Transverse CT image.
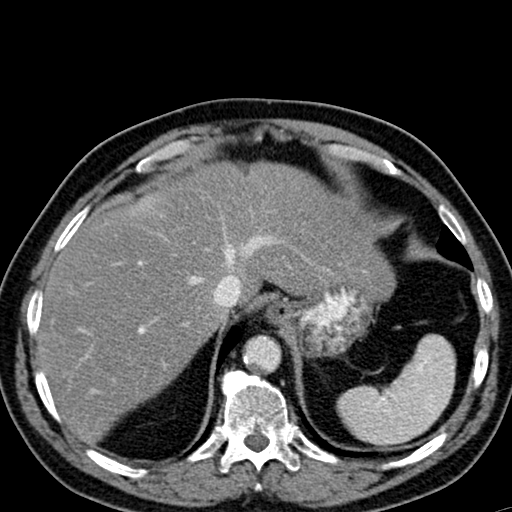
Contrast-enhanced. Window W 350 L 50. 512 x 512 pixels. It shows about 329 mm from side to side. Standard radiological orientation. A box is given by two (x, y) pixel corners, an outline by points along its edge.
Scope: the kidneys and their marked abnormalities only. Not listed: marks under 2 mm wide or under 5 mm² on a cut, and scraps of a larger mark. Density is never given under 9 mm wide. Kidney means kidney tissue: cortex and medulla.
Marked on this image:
This slice is less than 3 cm above the level of the kidneys and shows no kidney.